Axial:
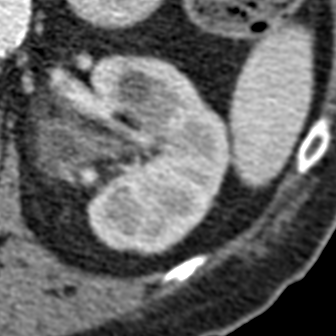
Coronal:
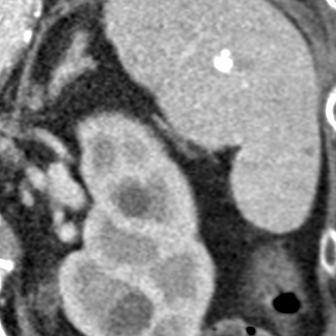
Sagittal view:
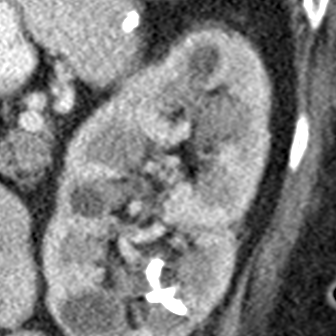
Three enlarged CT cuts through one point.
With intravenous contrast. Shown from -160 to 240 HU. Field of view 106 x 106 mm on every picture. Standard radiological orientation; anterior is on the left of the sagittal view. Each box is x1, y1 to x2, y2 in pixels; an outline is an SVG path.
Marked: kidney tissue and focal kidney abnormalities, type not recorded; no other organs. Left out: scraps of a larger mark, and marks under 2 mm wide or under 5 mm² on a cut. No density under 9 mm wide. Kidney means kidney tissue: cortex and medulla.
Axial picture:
Left kidney x1=84 y1=52 x2=231 y2=256, at the level of its mid portion.
1.2 x 1.1 cm focal lesion of the left kidney, anterior part, at x1=117 y1=68 x2=153 y2=105; attenuation near 5 HU, close to water in density.
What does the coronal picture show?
Left kidney tissue: outline M100 115H124L144 125L163 147L189 183L197 219V232L211 261L214 276L212 297L198 335H143L146 330L149 313L147 298L141 293H130L118 298L112 304L103 326L105 335H88L76 326L63 309L62 296L58 286V273L66 260L82 248L86 219L93 205L92 194L88 189L80 167L81 150L79 128L89 119Z (partly outside the picture).
Focal lesion of the left kidney, at x1=100 y1=290 x2=151 y2=335; partly outside the picture. Focal lesion of the left kidney, mid portion, 1.2 x 1.0 cm, at x1=116 y1=184 x2=154 y2=222.
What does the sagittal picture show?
Left kidney tissue: outline M205 26L226 29L241 36L249 43L263 62L270 88L269 149L262 174L259 178L258 190L252 197L249 208L242 221L235 270L228 288L217 307L188 335H118L120 333L115 325L117 318H121L125 323H137L140 311L167 306L172 301L177 286L175 267L179 258V235L177 230L169 225L164 218L168 185L175 182L191 183L195 181L215 151L214 145L201 137L203 129L201 123L194 118L192 120V129L188 136L163 145L150 146L146 150L143 159L127 171L122 182L129 194L114 213L113 226L107 239L106 258L101 267L100 285L103 292H88L68 296L65 299L62 312L63 326L59 327L47 303V283L43 269V244L56 210V196L60 190L62 173L67 163L69 145L75 134L96 110L119 93L141 72L163 59L174 45L193 30Z.
Focal lesion of the left kidney, at x1=59 y1=290 x2=123 y2=335; cut off by the picture's edge. The left kidney has a focal lesion of 1.3 x 1.0 cm, anterior mid portion, at x1=67 y1=184 x2=105 y2=222. Focal lesion of the left kidney, upper pole, 1.4 x 1.0 cm, at x1=178 y1=43 x2=225 y2=85.
The focal lesion at x1=117 y1=68 x2=153 y2=105 (axial), x1=116 y1=184 x2=154 y2=222 (coronal) and x1=67 y1=184 x2=105 y2=222 (sagittal) is one and the same: left kidney, anterior mid portion, 11 mm wide, 11 mm deep and 11 mm tall on these cuts.